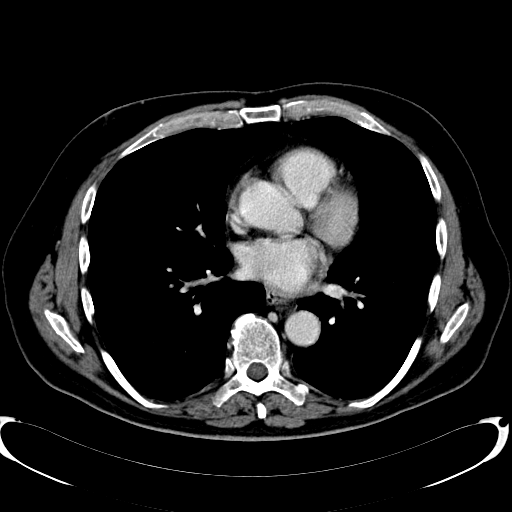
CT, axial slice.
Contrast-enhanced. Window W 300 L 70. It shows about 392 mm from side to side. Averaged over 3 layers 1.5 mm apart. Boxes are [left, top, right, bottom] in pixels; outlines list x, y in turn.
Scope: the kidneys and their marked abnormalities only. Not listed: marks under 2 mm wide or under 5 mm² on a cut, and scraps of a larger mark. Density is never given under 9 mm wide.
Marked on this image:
This slice is about 12 cm above the level of the kidneys and shows no kidney.